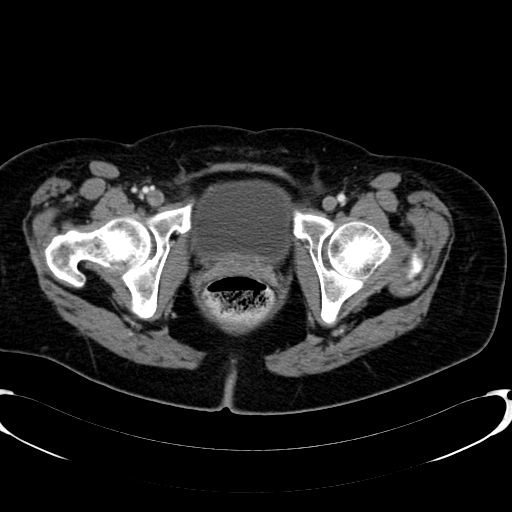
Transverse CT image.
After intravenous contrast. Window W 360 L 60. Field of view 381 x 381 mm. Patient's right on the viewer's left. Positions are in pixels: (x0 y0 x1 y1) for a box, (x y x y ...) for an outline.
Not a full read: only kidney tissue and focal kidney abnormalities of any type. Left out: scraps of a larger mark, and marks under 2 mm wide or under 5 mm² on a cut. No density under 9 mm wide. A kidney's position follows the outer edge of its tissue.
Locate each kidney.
No kidney is on this slice, which lies roughly 17 cm below the level of the kidneys.
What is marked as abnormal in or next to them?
None.